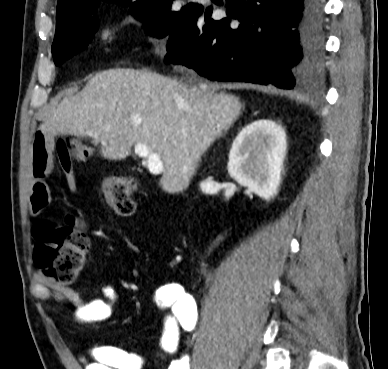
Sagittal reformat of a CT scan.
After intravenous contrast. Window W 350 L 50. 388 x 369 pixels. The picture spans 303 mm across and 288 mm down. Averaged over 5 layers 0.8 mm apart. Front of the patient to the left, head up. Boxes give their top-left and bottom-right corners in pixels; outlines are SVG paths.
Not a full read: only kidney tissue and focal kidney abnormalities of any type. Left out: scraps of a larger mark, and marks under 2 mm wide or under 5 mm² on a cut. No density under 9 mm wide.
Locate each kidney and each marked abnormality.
The right renal parenchyma is at x1=226 y1=117 x2=290 y2=202.
The right kidney shows no marked focal lesion here.